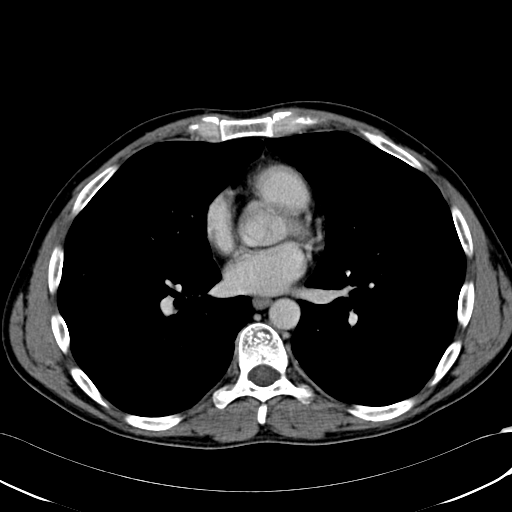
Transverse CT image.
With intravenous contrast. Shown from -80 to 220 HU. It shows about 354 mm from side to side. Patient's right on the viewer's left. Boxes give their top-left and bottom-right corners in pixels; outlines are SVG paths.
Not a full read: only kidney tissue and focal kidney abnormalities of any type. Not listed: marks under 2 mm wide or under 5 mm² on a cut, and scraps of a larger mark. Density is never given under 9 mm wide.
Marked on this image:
This slice is about 13 cm above the level of the kidneys and shows no kidney.